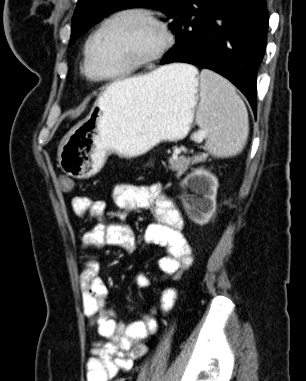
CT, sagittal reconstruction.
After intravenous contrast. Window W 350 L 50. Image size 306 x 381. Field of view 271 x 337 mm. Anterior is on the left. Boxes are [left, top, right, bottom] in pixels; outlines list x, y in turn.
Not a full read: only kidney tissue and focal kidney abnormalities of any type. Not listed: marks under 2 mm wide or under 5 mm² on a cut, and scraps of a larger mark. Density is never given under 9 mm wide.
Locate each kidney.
Left kidney tissue: [180, 166, 220, 226].
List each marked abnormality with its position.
No focal lesion is recorded in the left kidney on this cut.